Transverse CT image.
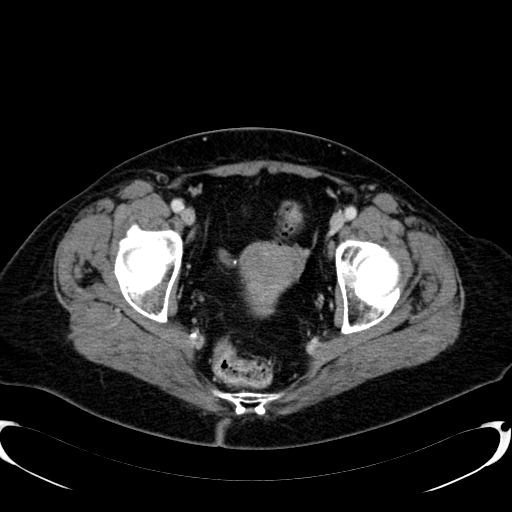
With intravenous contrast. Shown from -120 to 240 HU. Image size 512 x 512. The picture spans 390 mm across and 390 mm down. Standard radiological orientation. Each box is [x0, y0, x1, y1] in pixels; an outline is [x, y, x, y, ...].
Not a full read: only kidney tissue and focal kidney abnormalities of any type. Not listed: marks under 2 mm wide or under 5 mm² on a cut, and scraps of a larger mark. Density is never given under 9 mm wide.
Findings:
The slice lies below the level of the kidney, by about 14 cm; no kidney tissue is cut.